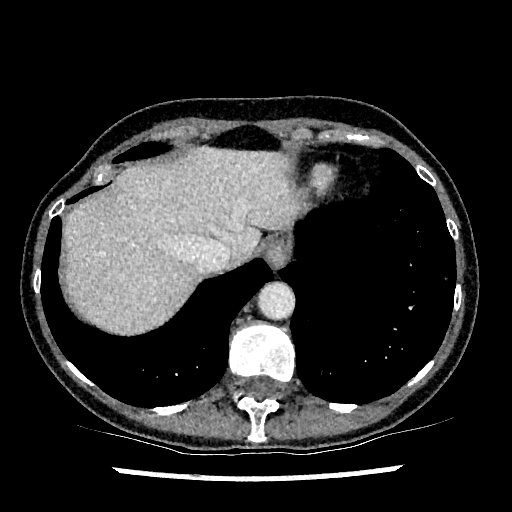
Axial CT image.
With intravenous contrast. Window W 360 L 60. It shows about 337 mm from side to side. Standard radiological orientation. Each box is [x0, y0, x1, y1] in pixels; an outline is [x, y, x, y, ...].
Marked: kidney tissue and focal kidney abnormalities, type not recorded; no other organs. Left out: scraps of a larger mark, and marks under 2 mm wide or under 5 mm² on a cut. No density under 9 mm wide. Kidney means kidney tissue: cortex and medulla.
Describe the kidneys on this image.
This slice is less than 3 cm above the level of the kidneys and shows no kidney.